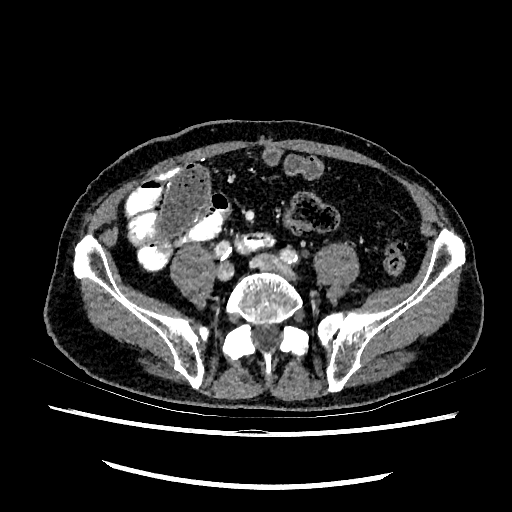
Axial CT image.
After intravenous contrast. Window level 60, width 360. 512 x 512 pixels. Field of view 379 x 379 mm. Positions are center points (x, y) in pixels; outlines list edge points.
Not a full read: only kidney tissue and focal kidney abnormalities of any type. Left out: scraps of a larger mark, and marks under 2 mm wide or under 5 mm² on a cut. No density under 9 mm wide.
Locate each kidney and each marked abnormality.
The slice lies below the level of the kidneys, by roughly 7 cm; no kidney tissue is cut.